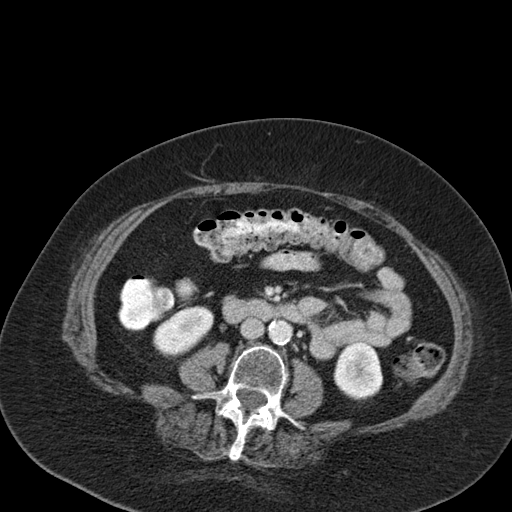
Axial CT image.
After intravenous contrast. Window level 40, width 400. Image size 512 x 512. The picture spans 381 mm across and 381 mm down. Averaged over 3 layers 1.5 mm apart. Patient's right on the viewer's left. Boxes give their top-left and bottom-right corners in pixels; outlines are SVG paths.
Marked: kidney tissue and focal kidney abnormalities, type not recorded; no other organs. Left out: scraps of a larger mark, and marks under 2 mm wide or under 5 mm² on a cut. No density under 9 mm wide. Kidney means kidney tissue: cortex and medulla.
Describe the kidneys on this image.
Right kidney x1=153 y1=305 x2=214 y2=357; the slice crosses its lower pole. Left kidney x1=333 y1=341 x2=384 y2=400, at the level of its lower pole.
No focal lesion is recorded in either kidney on this cut.